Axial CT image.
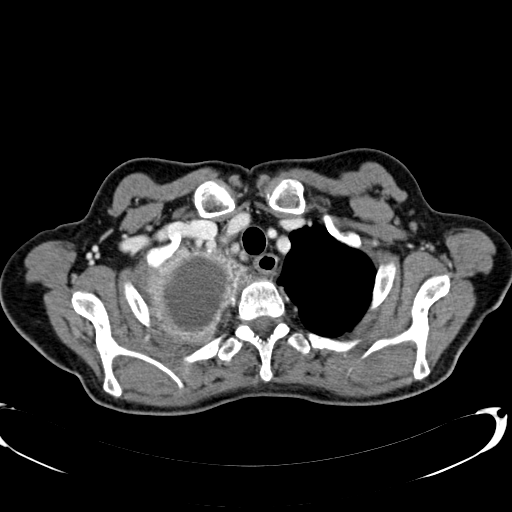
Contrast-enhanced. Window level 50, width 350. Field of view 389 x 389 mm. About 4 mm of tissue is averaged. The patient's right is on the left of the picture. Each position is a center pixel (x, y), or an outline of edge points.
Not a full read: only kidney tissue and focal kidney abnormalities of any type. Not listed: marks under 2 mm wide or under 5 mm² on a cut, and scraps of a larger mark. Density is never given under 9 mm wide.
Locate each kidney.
No kidney is on this slice, which lies about 25 cm above the level of the kidney.
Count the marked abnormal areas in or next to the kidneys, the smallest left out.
None.